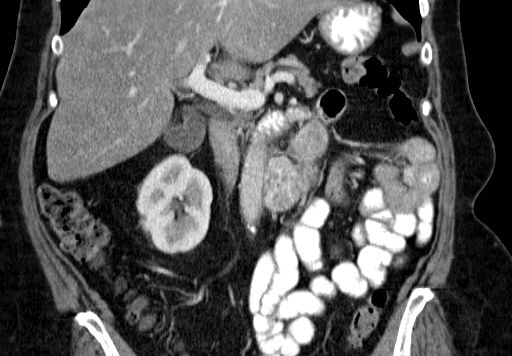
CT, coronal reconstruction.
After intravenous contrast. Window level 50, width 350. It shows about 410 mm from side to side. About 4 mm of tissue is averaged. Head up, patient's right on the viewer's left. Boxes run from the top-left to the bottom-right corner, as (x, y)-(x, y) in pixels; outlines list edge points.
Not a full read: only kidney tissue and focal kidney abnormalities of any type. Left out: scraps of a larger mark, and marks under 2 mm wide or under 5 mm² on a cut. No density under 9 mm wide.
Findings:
The right renal parenchyma is at (136, 154)-(213, 257). No left kidney on this image.
The right kidney shows no marked lesion here.